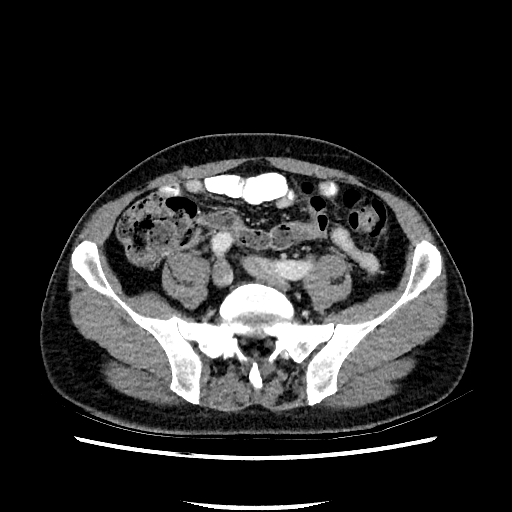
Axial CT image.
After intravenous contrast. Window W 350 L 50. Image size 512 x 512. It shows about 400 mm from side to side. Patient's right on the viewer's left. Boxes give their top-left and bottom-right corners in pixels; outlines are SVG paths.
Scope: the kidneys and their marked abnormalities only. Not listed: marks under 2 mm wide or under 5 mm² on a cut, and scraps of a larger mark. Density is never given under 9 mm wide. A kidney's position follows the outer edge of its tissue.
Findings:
No kidney is on this slice, which lies about 8 cm below the level of the kidneys.